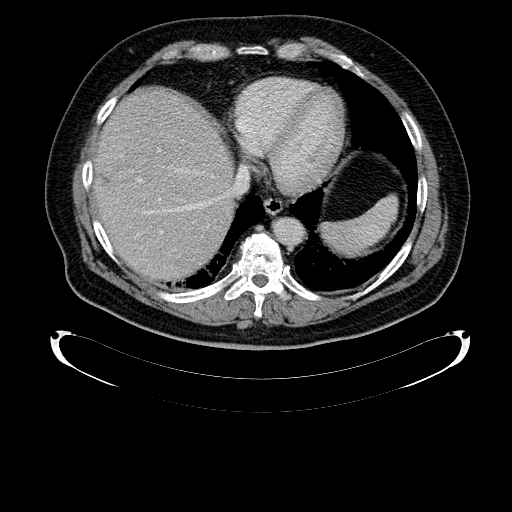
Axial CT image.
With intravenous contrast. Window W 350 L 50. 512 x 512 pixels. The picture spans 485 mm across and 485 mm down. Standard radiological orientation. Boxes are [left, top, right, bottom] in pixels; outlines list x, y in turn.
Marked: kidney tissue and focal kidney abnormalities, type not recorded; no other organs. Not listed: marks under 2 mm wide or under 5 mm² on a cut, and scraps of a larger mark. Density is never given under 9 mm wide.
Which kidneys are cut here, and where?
The slice lies above the level of the kidneys, by roughly 7 cm; no kidney tissue is cut.
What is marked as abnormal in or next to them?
None.